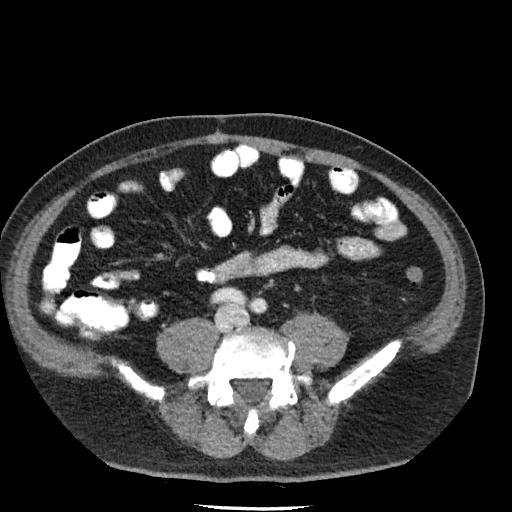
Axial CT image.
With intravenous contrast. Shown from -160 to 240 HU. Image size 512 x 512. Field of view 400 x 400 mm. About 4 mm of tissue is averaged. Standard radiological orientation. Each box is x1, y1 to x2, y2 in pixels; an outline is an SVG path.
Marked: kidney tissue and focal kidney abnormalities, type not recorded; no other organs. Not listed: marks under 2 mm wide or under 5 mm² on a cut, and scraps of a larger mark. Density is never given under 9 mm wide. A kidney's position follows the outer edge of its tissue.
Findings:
The slice lies below the level of the kidney, by less than 3 cm; no kidney tissue is cut.